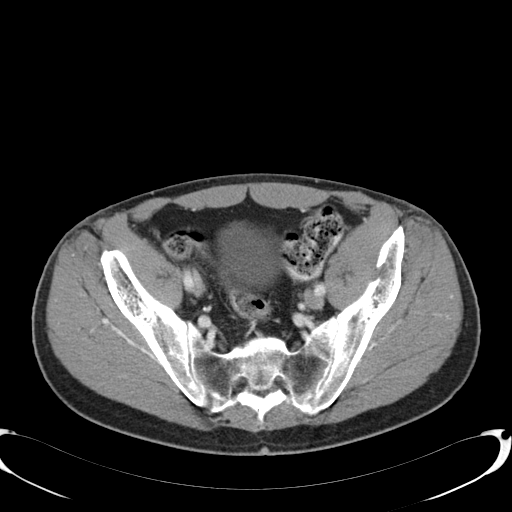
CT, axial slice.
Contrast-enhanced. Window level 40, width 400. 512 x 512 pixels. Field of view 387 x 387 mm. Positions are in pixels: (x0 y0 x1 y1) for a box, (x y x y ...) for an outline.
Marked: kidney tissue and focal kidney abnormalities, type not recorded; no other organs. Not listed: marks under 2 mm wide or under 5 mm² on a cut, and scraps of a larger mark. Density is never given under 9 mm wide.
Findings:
This slice is about 16 cm below the level of the kidney and shows no kidney.